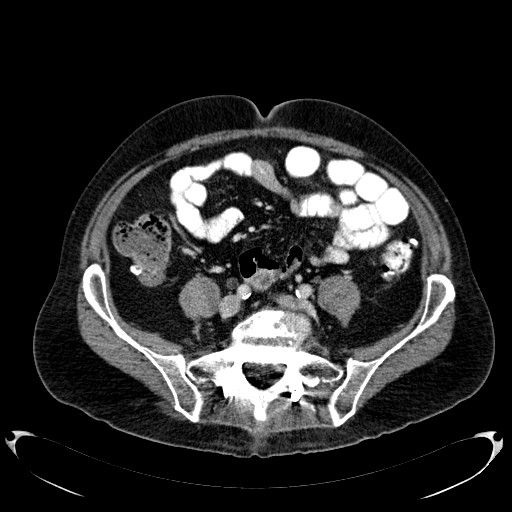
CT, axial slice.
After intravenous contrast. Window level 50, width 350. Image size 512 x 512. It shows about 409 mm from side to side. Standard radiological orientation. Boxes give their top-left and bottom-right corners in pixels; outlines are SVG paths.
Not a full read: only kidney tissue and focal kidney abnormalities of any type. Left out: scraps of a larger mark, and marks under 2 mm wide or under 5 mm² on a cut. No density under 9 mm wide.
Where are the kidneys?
The slice lies below the level of the kidneys, by roughly 6 cm; no kidney tissue is cut.
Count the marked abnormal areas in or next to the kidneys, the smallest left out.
None.